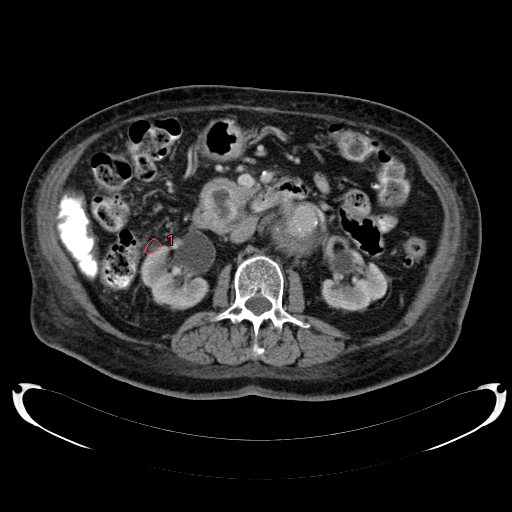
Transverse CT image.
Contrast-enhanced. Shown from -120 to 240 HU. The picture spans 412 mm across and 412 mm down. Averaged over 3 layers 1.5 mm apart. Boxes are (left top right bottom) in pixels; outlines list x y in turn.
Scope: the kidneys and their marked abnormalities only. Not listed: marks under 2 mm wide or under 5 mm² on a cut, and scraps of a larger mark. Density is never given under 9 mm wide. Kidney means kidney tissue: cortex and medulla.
Right kidney (140 244 209 310); the slice crosses its interpolar region. The left renal parenchyma is at (320 260 390 313), cut through its interpolar region.
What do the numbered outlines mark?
1. 12 x 9 mm focal lesion of the right kidney, anterior part.
Marked but not outlined on the picture:
Focal lesion of the left kidney, medial part, 6 x 5 mm, at (330 283 339 291).
6 x 5 mm focal lesion of the left kidney, lateral part, at (385 275 393 284).